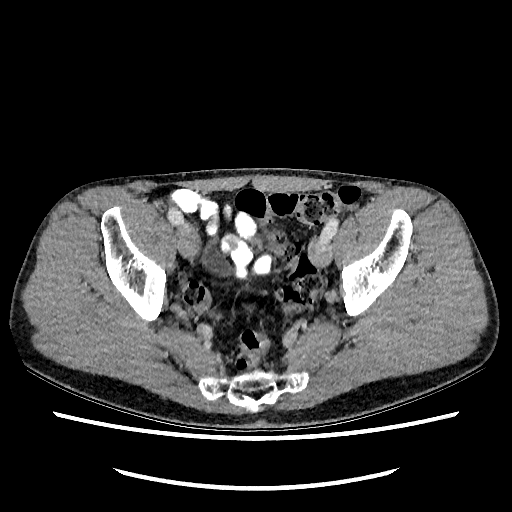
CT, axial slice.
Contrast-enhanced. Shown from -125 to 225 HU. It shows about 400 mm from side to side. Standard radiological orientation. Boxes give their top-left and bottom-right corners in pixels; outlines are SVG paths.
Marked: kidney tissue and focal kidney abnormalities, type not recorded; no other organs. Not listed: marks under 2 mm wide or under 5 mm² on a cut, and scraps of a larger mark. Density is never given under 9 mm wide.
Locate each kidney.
No kidney is on this slice, which lies about 15 cm below the level of the kidneys.
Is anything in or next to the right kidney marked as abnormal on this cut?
No.
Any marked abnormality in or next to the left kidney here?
No.